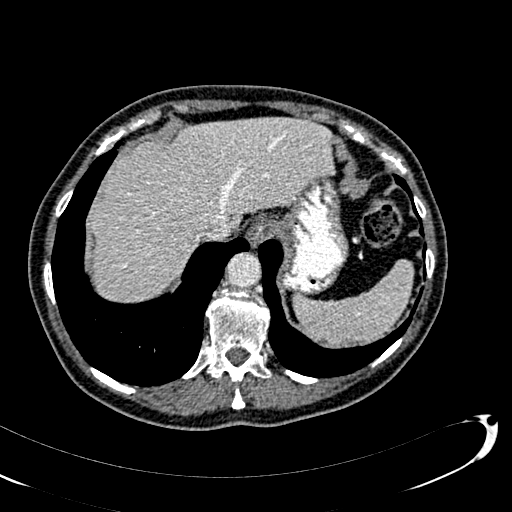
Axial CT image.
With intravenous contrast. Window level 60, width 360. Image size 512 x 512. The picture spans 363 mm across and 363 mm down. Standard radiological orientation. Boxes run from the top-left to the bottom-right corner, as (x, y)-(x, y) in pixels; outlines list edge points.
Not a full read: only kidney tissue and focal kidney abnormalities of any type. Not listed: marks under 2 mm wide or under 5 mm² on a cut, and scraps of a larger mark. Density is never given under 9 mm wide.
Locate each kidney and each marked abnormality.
The slice lies above the level of the kidneys, by roughly 3 cm; no kidney tissue is cut.